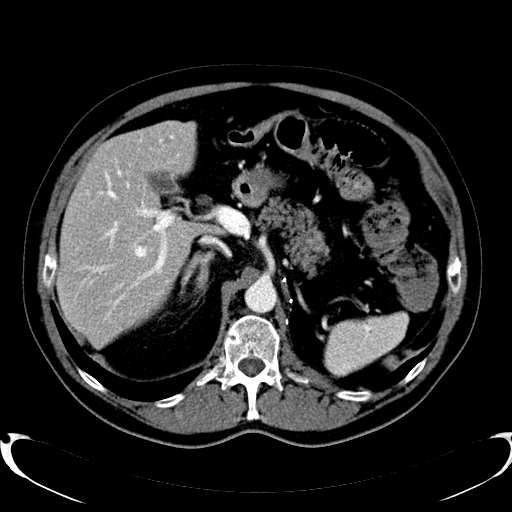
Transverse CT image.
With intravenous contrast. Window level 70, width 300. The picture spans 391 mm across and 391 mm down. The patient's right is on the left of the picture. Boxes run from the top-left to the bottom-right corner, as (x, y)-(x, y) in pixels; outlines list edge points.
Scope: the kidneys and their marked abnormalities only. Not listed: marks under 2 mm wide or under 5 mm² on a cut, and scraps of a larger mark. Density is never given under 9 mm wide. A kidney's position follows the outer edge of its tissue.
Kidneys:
This slice is less than 3 cm above the level of the kidney and shows no kidney.